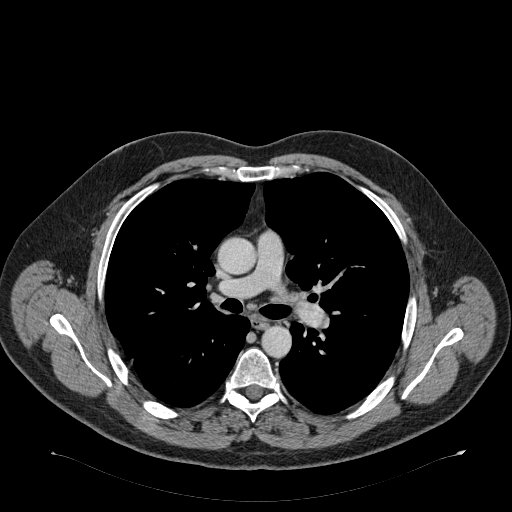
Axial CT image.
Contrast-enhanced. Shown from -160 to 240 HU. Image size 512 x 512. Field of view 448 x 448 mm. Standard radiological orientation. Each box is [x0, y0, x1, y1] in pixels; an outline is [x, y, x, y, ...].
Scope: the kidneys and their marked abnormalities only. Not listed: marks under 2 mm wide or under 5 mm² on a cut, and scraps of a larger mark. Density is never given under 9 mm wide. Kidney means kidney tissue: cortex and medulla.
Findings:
No kidney is on this slice, which lies about 17 cm above the level of the kidneys.